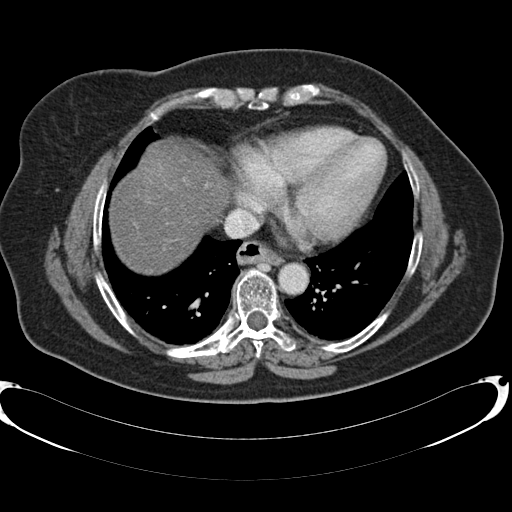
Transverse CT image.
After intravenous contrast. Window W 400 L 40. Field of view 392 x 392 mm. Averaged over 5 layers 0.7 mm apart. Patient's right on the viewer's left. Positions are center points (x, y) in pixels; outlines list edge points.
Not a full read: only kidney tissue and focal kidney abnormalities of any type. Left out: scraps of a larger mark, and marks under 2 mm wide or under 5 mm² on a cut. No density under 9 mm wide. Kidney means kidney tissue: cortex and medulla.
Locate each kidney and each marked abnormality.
No kidney is on this slice, which lies about 8 cm above the level of the kidneys.